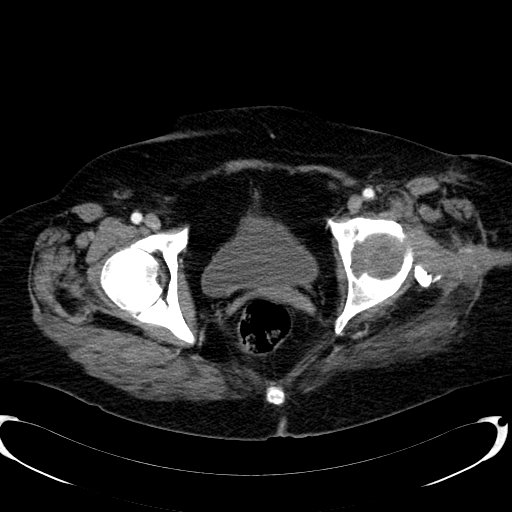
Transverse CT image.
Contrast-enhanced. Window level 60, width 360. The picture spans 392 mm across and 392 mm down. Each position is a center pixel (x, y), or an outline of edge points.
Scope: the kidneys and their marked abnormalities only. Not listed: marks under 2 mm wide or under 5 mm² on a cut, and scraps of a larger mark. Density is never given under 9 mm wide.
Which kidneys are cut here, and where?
This slice is roughly 19 cm below the level of the kidneys and shows no kidney.
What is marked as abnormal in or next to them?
None.